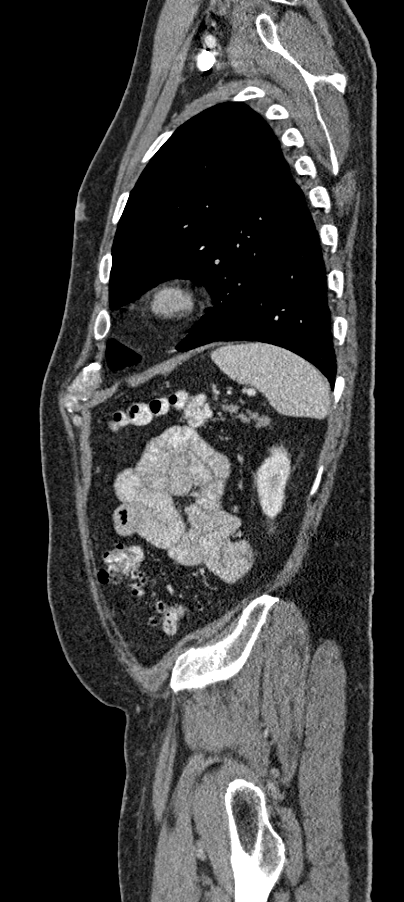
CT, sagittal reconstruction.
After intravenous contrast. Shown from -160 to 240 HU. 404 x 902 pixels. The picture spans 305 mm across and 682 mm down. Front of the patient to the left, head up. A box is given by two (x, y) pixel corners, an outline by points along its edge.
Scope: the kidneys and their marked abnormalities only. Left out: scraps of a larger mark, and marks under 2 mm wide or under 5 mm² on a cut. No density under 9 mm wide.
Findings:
Left kidney tissue: outline (275, 449) (288, 453) (291, 460) (291, 471) (285, 489) (285, 499) (282, 509) (274, 519) (268, 519) (260, 505) (259, 496) (256, 491) (255, 477) (264, 459) (272, 454).
The left kidney shows no marked lesion here.